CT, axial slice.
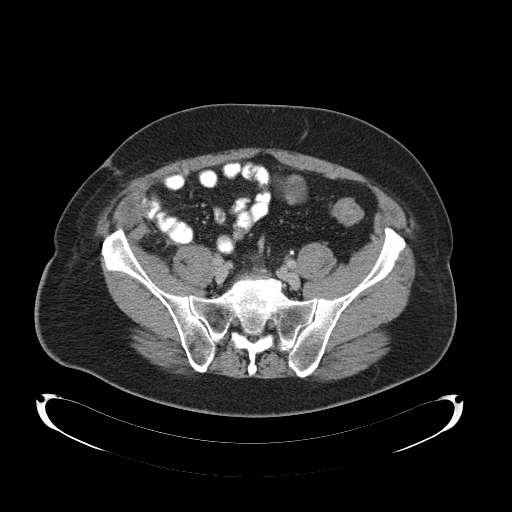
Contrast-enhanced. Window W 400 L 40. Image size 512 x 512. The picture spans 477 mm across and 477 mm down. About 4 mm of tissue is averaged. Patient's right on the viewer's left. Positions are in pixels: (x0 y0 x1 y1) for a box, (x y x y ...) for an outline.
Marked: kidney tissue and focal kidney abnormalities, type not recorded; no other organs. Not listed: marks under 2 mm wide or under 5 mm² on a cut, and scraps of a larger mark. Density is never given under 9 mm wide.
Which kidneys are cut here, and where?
This slice is roughly 10 cm below the level of the kidneys and shows no kidney.
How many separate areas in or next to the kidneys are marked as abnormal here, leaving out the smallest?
None.